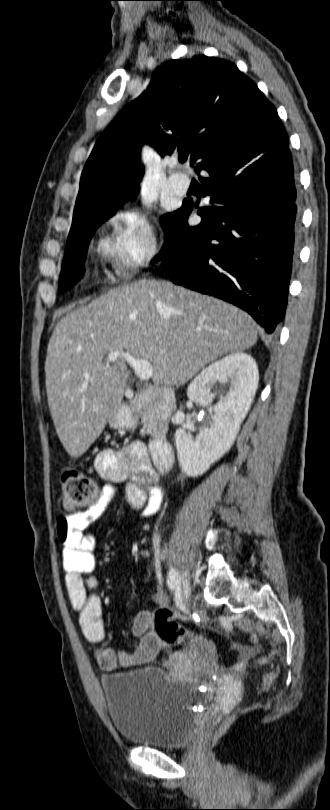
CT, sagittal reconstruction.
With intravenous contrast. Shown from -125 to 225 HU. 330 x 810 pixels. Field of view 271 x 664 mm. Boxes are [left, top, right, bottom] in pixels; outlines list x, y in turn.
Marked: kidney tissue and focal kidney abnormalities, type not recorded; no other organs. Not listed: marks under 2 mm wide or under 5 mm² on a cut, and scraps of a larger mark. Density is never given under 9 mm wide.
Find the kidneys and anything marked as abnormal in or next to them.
The right renal parenchyma is at [173, 351, 260, 477].
No focal lesion is recorded in the right kidney on this cut.